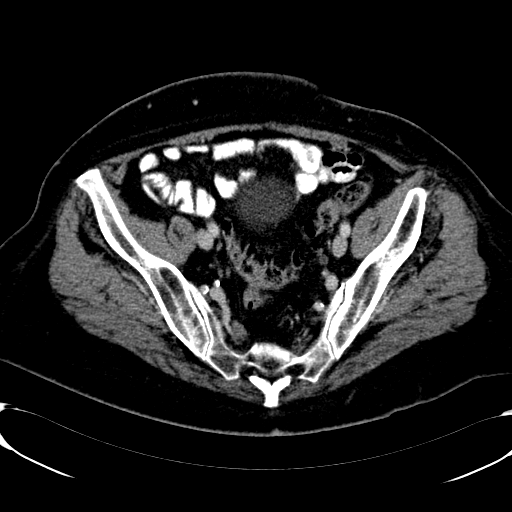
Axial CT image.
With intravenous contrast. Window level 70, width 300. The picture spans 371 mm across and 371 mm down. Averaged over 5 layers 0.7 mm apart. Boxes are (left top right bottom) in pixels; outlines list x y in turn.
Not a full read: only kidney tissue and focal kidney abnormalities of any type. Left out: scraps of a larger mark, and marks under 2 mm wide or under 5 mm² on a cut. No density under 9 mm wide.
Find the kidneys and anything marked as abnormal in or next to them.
This slice is about 10 cm below the level of the kidneys and shows no kidney.